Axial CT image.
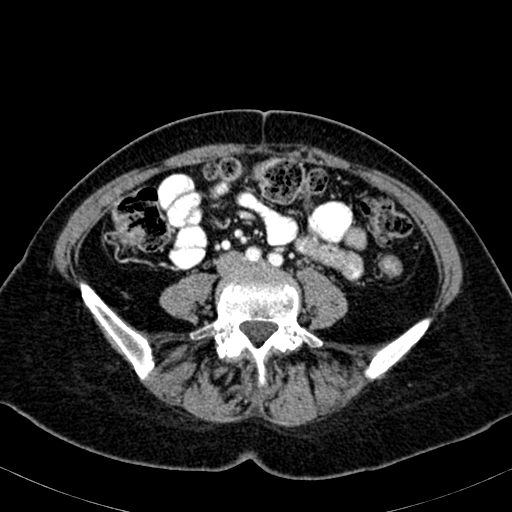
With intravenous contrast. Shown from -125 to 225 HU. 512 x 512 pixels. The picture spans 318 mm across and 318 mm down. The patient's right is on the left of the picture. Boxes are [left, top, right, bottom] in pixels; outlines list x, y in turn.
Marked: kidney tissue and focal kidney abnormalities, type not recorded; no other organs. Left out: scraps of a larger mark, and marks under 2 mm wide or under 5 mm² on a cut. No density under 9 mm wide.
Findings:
This slice is roughly 5 cm below the level of the kidneys and shows no kidney.